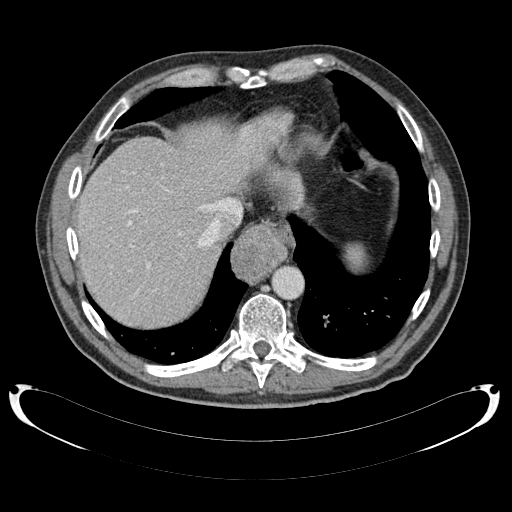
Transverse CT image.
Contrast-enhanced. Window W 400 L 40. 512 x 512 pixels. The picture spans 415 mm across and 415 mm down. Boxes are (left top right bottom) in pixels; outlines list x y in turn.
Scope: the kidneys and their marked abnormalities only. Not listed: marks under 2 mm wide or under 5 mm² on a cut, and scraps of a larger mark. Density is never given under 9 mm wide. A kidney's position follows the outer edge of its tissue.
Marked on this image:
This slice is roughly 6 cm above the level of the kidneys and shows no kidney.